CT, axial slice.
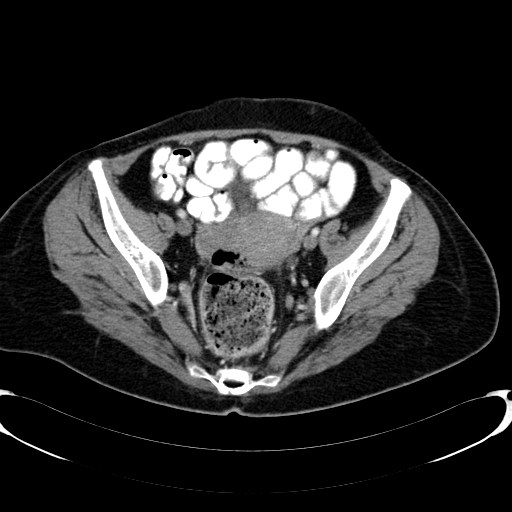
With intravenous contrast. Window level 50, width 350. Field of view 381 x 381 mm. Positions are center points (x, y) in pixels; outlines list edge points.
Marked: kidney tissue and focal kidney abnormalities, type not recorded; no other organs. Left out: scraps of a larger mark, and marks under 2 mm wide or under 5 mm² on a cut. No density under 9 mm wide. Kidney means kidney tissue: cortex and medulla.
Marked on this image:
The slice lies below the level of the kidneys, by about 10 cm; no kidney tissue is cut.